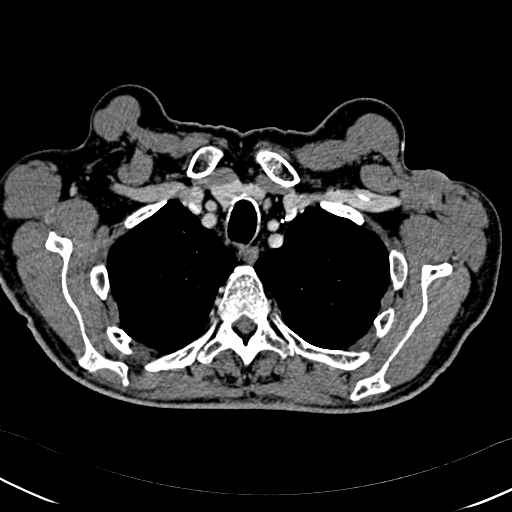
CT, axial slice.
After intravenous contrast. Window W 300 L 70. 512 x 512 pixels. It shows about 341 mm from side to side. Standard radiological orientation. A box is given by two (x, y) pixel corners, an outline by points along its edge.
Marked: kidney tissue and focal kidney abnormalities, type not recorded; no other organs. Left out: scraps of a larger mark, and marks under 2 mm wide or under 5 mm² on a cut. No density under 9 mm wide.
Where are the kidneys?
This slice is about 22 cm above the level of the kidneys and shows no kidney.
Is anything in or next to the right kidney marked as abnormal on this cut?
No.
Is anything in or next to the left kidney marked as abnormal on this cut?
No.